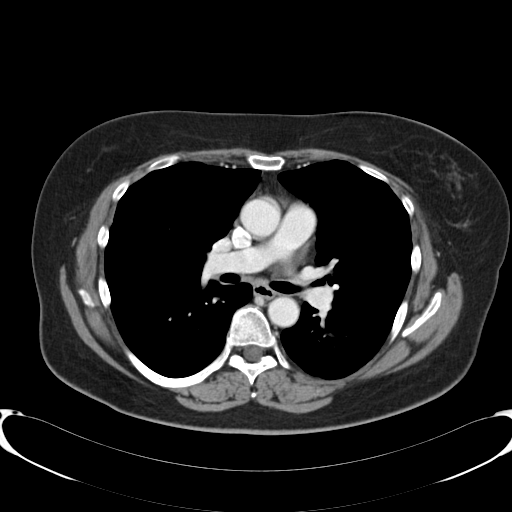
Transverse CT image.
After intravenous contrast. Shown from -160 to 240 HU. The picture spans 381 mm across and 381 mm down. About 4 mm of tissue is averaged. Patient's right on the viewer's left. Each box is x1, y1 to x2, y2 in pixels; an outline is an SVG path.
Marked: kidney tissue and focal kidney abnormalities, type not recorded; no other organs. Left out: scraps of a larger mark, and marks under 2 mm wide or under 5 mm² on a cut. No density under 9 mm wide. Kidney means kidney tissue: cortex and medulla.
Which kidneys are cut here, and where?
This slice is about 15 cm above the level of the kidneys and shows no kidney.
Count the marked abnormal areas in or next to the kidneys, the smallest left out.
None.